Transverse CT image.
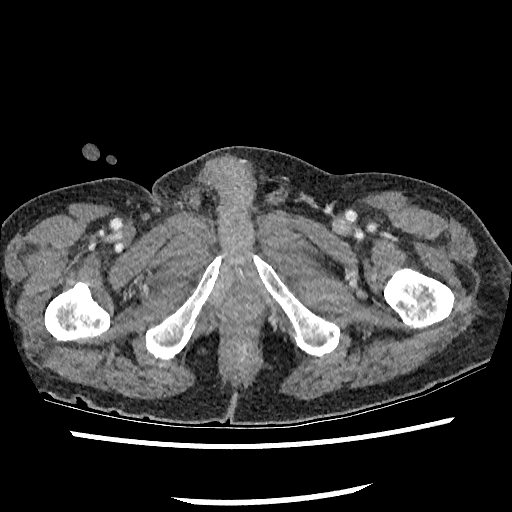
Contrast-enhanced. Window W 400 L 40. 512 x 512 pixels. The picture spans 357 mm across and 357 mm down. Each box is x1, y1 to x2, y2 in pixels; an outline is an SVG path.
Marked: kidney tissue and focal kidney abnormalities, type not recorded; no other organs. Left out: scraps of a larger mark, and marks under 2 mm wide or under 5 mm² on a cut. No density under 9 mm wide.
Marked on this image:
The slice lies below the level of the kidneys, by about 16 cm; no kidney tissue is cut.